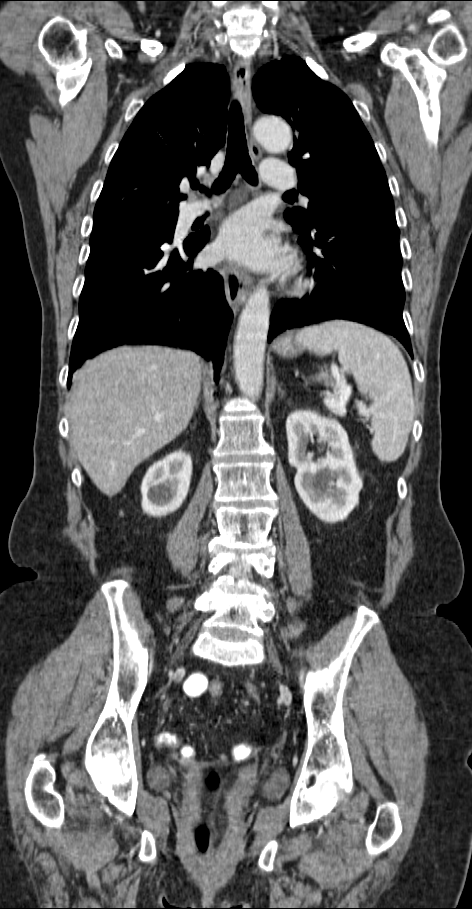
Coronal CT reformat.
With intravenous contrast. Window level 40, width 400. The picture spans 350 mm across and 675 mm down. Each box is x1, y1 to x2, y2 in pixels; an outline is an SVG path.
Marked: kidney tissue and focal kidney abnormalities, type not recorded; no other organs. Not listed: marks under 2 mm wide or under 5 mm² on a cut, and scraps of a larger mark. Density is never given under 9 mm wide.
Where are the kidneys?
Right kidney tissue: x1=140 y1=447 x2=195 y2=517. Left kidney x1=284 y1=408 x2=364 y2=525.
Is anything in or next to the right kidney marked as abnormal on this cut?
Yes. Abnormality of the right kidney, 2.0 x 1.8 cm, at x1=146 y1=482 x2=175 y2=506; attenuation near 10 HU, lower than the kidney tissue beside it (about 160 HU).
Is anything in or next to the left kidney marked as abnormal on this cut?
Yes. Abnormality of the left kidney, middle third, 1.8 x 1.6 cm, at x1=310 y1=468 x2=335 y2=494; attenuation near 5 HU, near water density, lower than the kidney tissue beside it (about 95 HU).